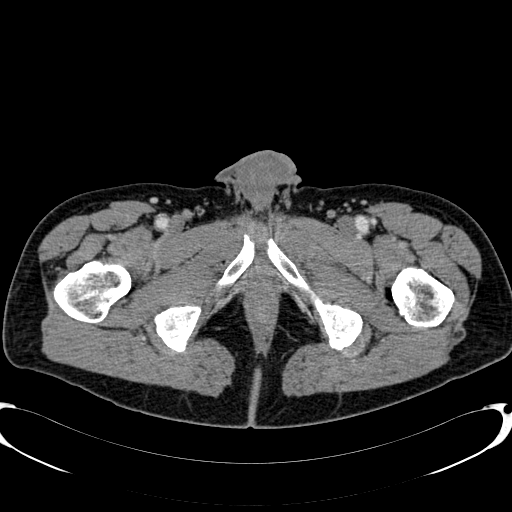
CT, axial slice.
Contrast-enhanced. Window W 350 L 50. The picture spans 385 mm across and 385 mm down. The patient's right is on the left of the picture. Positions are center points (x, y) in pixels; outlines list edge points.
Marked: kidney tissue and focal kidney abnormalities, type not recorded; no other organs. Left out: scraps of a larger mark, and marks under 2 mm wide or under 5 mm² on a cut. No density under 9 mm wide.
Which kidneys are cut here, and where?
This slice is about 20 cm below the level of the kidneys and shows no kidney.
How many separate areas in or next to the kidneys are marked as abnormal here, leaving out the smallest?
None.